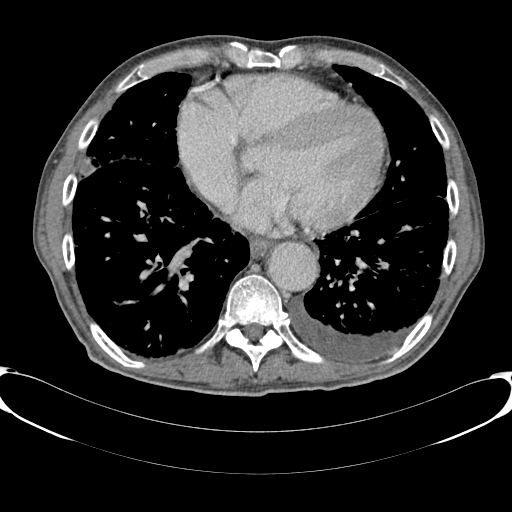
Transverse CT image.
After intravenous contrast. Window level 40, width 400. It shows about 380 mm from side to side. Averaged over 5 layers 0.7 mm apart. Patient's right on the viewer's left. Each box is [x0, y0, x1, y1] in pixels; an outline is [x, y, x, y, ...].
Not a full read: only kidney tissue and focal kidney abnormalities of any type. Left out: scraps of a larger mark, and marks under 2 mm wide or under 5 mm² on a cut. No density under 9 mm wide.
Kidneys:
The slice lies above the level of the kidneys, by about 7 cm; no kidney tissue is cut.